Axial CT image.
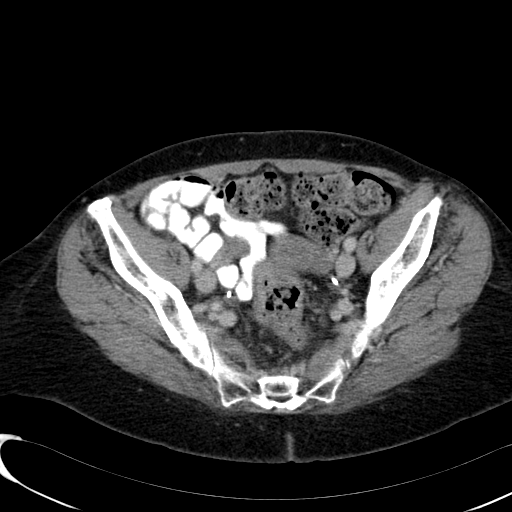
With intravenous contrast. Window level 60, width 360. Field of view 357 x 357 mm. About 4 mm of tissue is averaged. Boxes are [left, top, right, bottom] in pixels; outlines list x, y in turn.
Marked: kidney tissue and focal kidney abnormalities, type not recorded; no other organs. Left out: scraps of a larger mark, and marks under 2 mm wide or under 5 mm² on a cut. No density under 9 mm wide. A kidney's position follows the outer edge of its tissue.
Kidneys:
The slice lies below the level of the kidneys, by about 11 cm; no kidney tissue is cut.